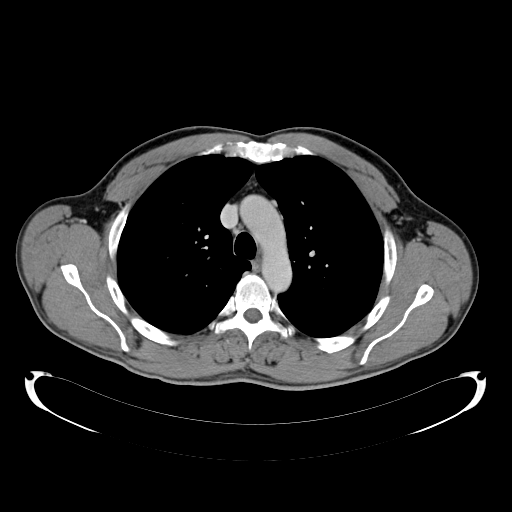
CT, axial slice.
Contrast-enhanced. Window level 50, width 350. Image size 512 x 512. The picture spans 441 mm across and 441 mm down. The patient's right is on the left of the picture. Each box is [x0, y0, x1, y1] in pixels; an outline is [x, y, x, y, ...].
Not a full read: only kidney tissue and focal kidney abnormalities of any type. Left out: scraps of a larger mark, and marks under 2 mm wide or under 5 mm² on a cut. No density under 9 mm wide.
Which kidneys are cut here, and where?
No kidney is on this slice, which lies roughly 21 cm above the level of the kidneys.
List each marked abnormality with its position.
None.